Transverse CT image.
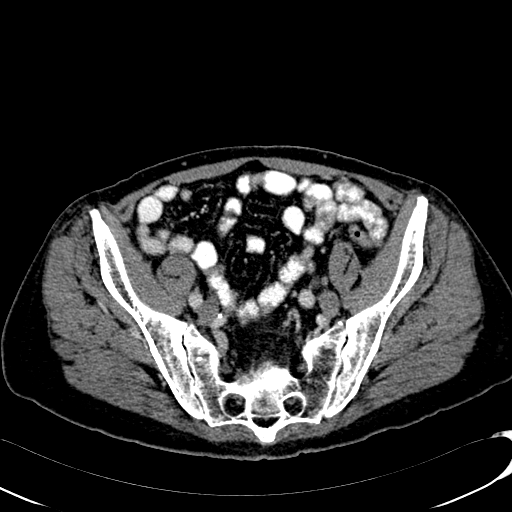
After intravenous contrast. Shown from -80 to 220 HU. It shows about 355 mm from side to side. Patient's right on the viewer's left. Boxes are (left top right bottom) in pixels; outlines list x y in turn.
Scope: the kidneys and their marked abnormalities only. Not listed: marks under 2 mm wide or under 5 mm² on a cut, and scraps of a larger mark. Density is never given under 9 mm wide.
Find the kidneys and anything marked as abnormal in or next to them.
The slice lies below the level of the kidneys, by roughly 9 cm; no kidney tissue is cut.